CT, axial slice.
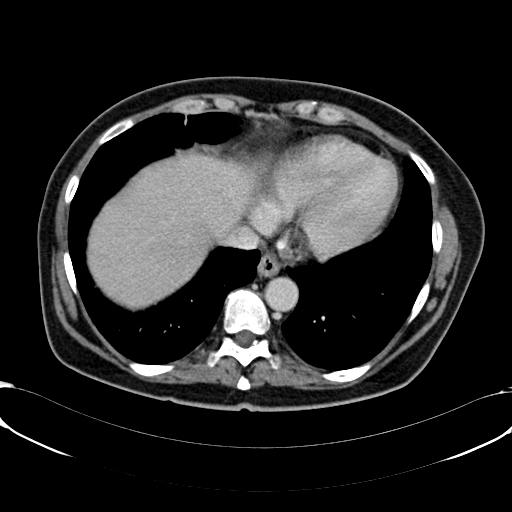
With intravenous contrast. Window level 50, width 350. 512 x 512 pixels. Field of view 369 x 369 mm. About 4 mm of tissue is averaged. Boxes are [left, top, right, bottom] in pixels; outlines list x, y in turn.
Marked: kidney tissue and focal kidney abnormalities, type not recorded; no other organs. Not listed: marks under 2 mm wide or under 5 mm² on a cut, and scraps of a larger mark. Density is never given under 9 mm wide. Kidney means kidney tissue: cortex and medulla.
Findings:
The slice lies above the level of the kidneys, by roughly 6 cm; no kidney tissue is cut.